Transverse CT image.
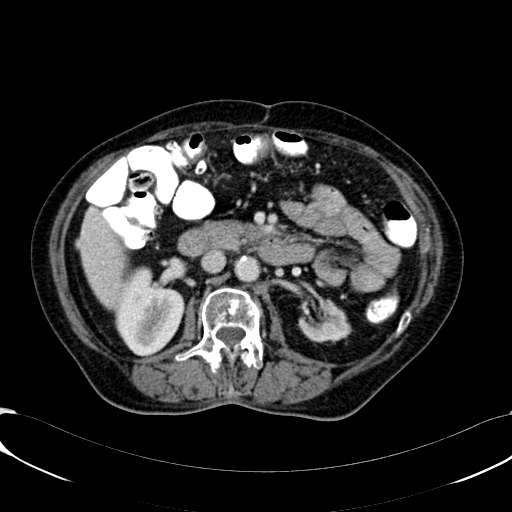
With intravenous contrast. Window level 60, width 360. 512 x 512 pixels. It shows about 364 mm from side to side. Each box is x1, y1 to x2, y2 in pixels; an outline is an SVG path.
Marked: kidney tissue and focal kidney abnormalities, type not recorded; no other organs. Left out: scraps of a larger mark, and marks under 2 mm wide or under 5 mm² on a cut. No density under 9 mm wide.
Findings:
Right kidney tissue: outline M140 269L147 270L150 273L151 281L148 284L149 288H156L152 289V290L168 289L176 291L183 297V301L185 303L181 324L179 325V329H177V332L159 352L149 356H139L135 354L127 346L120 336L118 325L119 313L122 302L125 297L127 285L134 273Z; the slice crosses its upper pole. Left kidney tissue: outline M326 300L333 301L331 302L335 303L333 304L336 305L335 306L339 309L340 313L345 316L350 327V334L342 338L341 340H329L325 342H316L312 339H309L305 335L302 328L301 327L299 328V319H304L309 324L318 327L321 326L325 322L327 314L324 302Z, cut through its interpolar region.
No abnormality is recorded in either kidney on this cut.